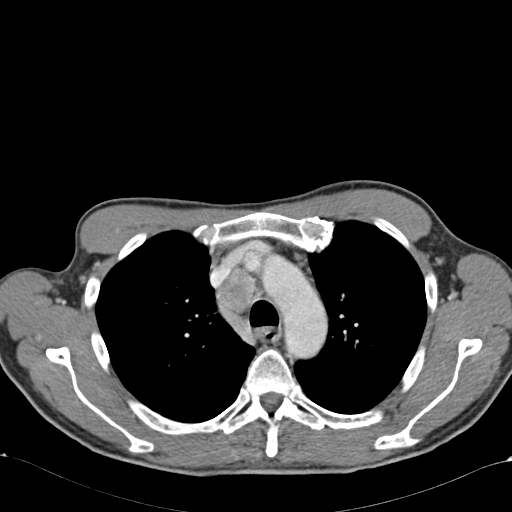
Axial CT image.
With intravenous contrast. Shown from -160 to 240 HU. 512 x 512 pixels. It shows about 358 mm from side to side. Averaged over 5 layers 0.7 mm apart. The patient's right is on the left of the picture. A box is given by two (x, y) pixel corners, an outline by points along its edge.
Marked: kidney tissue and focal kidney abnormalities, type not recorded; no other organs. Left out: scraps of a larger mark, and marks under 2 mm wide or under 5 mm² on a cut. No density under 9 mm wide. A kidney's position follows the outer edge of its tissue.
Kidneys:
This slice is roughly 21 cm above the level of the kidney and shows no kidney.